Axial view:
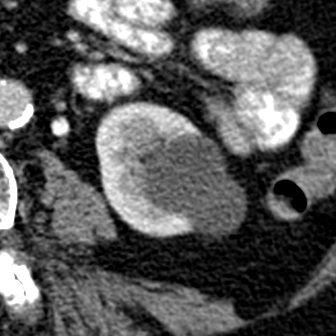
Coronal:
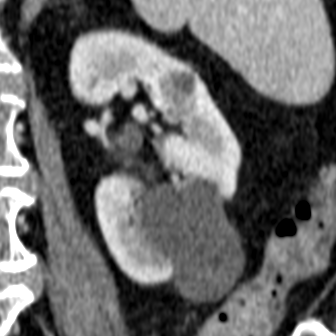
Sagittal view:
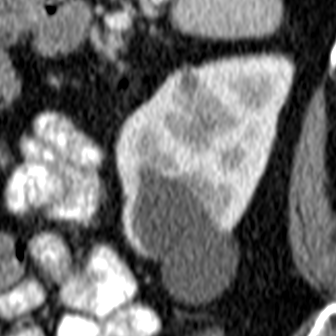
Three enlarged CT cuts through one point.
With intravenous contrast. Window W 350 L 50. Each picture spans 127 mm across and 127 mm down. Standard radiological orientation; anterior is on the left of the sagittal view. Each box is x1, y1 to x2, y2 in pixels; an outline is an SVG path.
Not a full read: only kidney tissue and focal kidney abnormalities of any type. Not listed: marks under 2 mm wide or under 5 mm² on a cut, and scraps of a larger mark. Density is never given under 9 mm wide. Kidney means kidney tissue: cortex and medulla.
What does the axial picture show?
Left kidney tissue: outline M130 102H152L157 107L175 111L179 113L181 117H185L191 121V123L200 131V135L188 133L170 138L149 148L142 154L144 196L154 208L166 214H181L185 216L193 226L191 232L181 235H151L140 232L132 228L130 224L122 220L121 217L111 209L107 193L103 191V181L101 179V161L96 145V134L103 117H105L109 111L117 107H124Z; the slice crosses its lower pole.
- 46 mm focal lesion of the left kidney, lateral part, outline M187 133L204 136L218 148V154L222 158V164L227 178L243 192V220L239 228L219 239H211L201 233L194 232L193 227L184 216L180 214H165L153 208L144 197L142 153L148 148L169 138Z; attenuation near 10 HU, close to water in density, hypodense to the adjacent parenchyma (105 HU).
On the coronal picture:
Left kidney tissue: in two parts, outline M101 32H117L137 36L151 44L156 45L162 51L172 54L179 60L184 61L191 68V72L175 73L169 79L172 86L182 96L191 95L194 89L195 78L201 77L209 96L214 101L215 105L220 109L226 122L230 125L231 130L240 146L241 160L237 184L232 196L228 201L231 218L230 222H227L224 217L223 197L218 186L212 180L195 179L187 183H177L175 181L167 163V137L180 129L174 124V119L172 117L164 116L159 112L144 85L138 84L131 92L116 93L108 101L100 104H89L76 98L72 91L70 74L74 46L81 37Z and outline M112 178L125 179L137 185L145 192L144 199L133 201L135 203L139 204L137 211V213L141 217L138 222L139 229L148 236L150 241L149 245L160 254L165 255L171 261L172 274L169 278L153 284L144 283L131 278L123 270L111 253L101 231L98 216L97 196L100 186L106 180Z.
- 50 mm focal lesion of the left kidney, lateral lower pole, outline M192 179H211L218 184L224 200L223 211L225 218L233 228L239 240L242 253V268L231 288L226 291L217 301L199 304L186 301L173 282L170 261L164 255L159 254L149 246L148 238L138 229V220L141 217L136 213L139 206L132 201L143 199L147 192L152 191L161 184L186 183Z.
- Focal lesion of the left kidney, lateral part, 11 mm, at x1=167 y1=70 x2=199 y2=99.
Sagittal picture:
Left kidney tissue: outline M254 54H279L287 57L294 66V76L288 97L280 110L277 123V134L270 150L268 162L264 167L259 184L242 217L231 235H227L219 228L210 210L204 206L205 201L203 197L198 195L194 190L195 186L193 184L187 180H174L167 176L160 175L153 168H145L141 174L142 182L144 186L140 190L139 196L132 209V226L145 253H138L127 238L123 226L122 217L125 199L117 163V144L122 126L131 114L138 108L142 107L155 94L167 77L177 70H182V90L186 94H189L197 86L196 77L191 72V68L207 62L220 60L225 57H248Z.
58 mm focal lesion of the left kidney, lower pole, outline M147 167L155 168L161 175L169 176L172 179H187L193 183L195 185L194 189L204 197L205 205L211 210L220 228L239 244L238 253L235 257L236 263L233 280L227 285V288L221 295L211 301L209 306H188L176 296L171 294L169 292L162 261L147 254L134 234L131 225L133 217L132 207L139 194L140 188L143 185L141 178L142 169Z.
9 mm focal lesion of the left kidney, anterior part, at x1=179 y1=70 x2=200 y2=97.
The focal lesion at x1=140 y1=131 x2=245 y2=241 (axial), x1=130 y1=177 x2=244 y2=306 (coronal) and x1=129 y1=165 x2=241 y2=308 (sagittal) is one and the same: left kidney, lateral lower pole, transverse 42 mm, AP 41 mm, craniocaudal 53 mm.